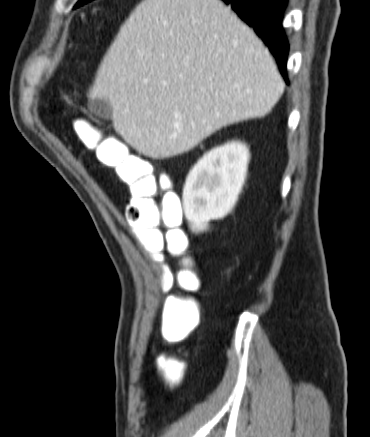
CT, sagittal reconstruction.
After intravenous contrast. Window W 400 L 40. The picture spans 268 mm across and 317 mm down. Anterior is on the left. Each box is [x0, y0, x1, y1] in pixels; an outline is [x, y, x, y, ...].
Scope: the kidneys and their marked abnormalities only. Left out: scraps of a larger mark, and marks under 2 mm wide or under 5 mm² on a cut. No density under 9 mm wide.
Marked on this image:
The right renal parenchyma is at [180, 141, 251, 234].
No focal abnormality is recorded in the right kidney on this cut.